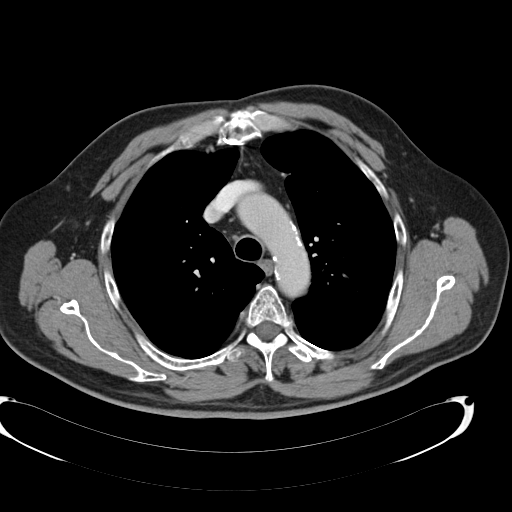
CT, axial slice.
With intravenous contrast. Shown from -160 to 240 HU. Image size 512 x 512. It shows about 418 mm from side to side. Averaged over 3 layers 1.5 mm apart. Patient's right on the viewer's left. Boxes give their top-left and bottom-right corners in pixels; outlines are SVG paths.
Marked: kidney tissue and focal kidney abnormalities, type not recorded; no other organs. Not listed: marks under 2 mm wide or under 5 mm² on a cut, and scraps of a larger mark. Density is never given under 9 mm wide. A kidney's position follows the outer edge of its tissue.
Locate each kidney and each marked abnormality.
This slice is about 21 cm above the level of the kidneys and shows no kidney.